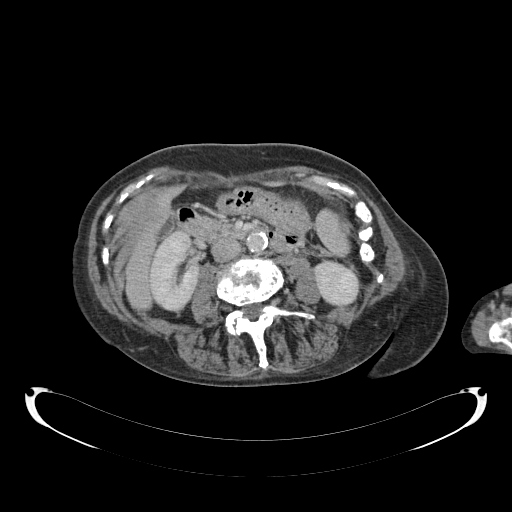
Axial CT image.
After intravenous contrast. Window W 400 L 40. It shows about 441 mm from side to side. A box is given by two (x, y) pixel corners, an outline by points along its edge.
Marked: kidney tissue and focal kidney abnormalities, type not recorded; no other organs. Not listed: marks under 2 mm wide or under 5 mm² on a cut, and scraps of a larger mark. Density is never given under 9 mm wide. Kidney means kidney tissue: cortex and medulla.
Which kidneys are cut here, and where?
Right kidney tissue: outline (176, 231) (186, 233) (190, 238) (191, 246) (189, 249) (189, 256) (187, 253) (184, 261) (175, 272) (176, 284) (178, 285) (181, 281) (183, 274) (188, 267) (188, 258) (190, 265) (192, 260) (195, 260) (198, 263) (199, 275) (191, 298) (183, 310) (168, 311) (159, 306) (153, 297) (150, 285) (150, 270) (154, 255) (159, 245) (168, 236). Left kidney tissue: outline (326, 261) (335, 262) (350, 269) (356, 276) (360, 290) (352, 303) (344, 305) (334, 305) (326, 301) (322, 296) (317, 284) (316, 266); the slice crosses its lower third.
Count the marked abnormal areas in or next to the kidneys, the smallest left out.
None.
No focal abnormality is marked in either kidney on this image.